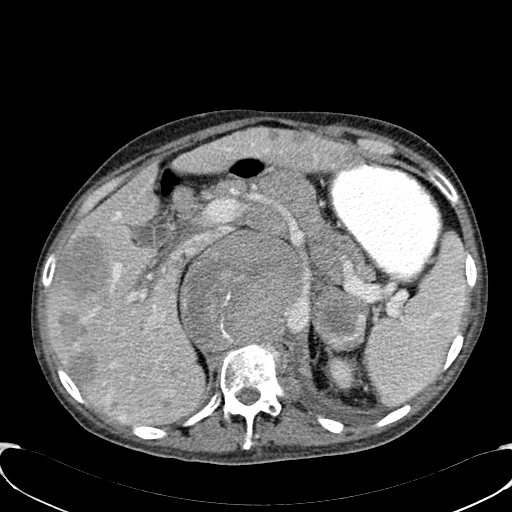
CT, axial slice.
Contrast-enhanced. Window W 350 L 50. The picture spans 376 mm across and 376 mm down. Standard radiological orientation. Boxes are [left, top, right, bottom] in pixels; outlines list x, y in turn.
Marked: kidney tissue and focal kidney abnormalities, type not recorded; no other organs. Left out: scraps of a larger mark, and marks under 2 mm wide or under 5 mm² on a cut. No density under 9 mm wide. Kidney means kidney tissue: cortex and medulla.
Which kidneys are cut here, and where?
The right kidney is not seen on this cut. Left kidney tissue: outline [335, 361, 343, 361, 349, 365, 352, 369, 353, 373, 352, 382, 347, 387, 340, 386, 335, 381, 331, 374, 332, 364]; the slice crosses its upper pole.
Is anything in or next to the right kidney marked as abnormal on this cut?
No.
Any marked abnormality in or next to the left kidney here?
No. No focal abnormality is marked in the left kidney on this image.